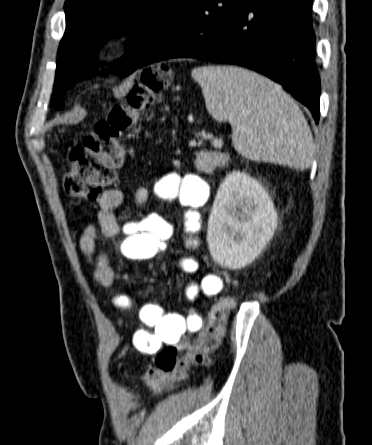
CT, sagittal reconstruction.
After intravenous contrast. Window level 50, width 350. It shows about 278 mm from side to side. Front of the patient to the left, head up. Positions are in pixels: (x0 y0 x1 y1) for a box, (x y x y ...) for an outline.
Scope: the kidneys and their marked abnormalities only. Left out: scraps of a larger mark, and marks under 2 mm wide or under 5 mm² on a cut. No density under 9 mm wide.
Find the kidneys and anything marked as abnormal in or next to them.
Left kidney tissue: outline (233 172 243 172 247 174 268 191 268 193 274 201 275 211 278 217 275 233 272 239 258 257 243 269 224 269 212 258 210 246 208 243 208 227 210 215 218 188 221 182).
The left kidney shows no marked abnormality here.